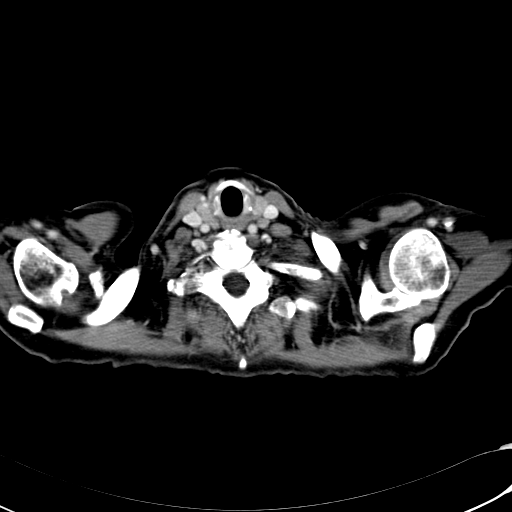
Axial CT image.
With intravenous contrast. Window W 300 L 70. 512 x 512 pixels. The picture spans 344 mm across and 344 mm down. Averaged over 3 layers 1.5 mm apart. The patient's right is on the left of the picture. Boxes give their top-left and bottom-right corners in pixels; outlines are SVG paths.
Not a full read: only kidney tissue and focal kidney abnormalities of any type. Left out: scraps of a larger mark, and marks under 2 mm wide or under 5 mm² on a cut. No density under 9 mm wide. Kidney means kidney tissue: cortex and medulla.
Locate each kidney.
This slice is roughly 24 cm above the level of the kidneys and shows no kidney.
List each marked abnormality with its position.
None.